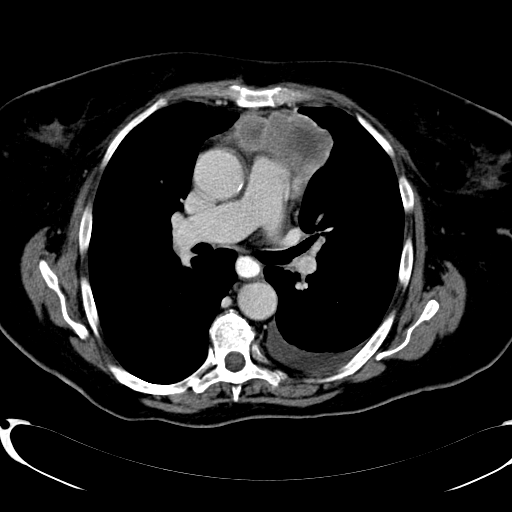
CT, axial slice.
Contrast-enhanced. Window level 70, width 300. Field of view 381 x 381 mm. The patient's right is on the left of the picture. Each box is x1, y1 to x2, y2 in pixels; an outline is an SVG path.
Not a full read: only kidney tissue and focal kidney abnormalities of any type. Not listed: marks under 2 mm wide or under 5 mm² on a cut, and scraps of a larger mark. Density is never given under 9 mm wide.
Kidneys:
This slice is roughly 14 cm above the level of the kidneys and shows no kidney.